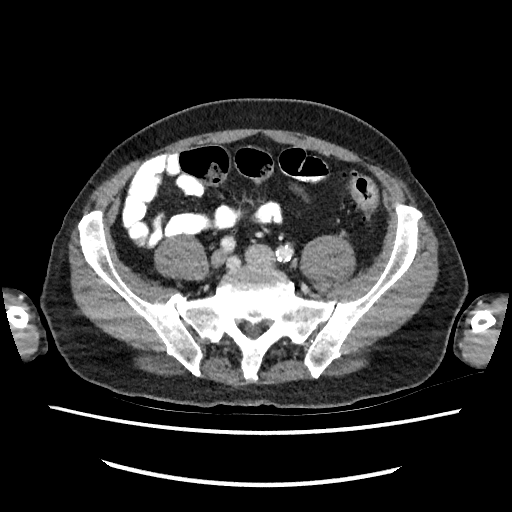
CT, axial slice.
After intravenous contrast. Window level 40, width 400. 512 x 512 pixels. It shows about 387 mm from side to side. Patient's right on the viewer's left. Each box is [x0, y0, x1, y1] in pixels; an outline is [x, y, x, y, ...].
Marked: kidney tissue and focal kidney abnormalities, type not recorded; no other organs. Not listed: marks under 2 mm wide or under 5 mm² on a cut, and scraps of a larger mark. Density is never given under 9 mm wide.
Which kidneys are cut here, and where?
The slice lies below the level of the kidney, by roughly 8 cm; no kidney tissue is cut.
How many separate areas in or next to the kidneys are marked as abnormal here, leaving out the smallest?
None.